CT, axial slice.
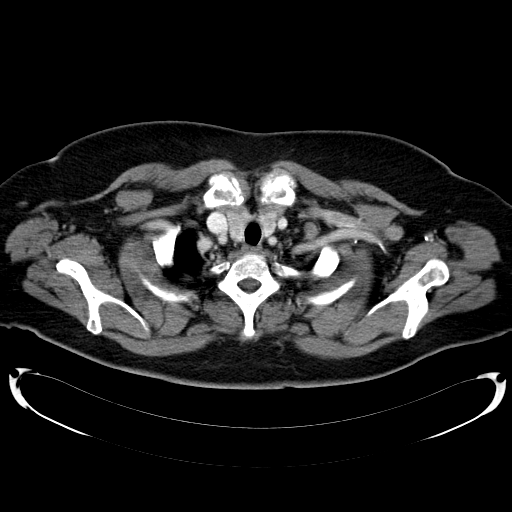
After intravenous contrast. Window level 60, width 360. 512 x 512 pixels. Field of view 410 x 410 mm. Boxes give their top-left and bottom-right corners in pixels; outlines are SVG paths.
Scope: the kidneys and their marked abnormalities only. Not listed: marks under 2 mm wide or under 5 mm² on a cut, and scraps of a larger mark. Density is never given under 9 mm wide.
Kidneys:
The slice lies above the level of the kidney, by about 31 cm; no kidney tissue is cut.